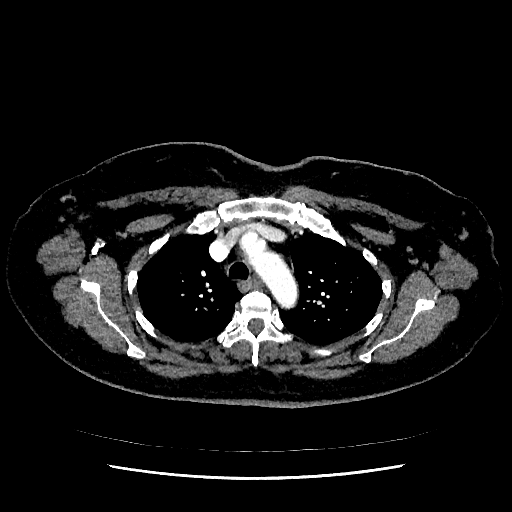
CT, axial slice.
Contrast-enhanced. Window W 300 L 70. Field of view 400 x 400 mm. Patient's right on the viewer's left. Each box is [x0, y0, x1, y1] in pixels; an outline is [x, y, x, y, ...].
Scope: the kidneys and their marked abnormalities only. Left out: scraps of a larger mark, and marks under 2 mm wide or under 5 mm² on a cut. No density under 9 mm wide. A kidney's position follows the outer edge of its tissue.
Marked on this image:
The slice lies above the level of the kidneys, by roughly 17 cm; no kidney tissue is cut.